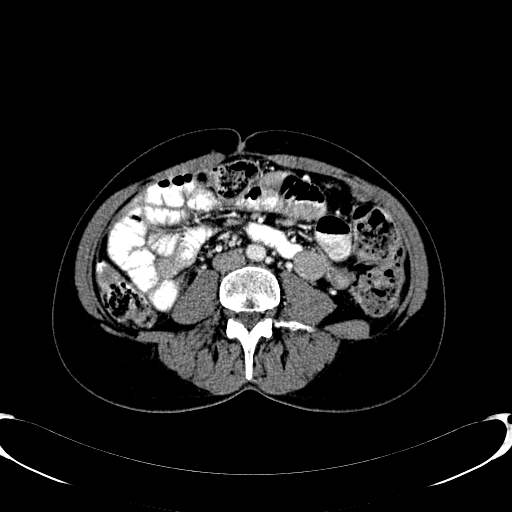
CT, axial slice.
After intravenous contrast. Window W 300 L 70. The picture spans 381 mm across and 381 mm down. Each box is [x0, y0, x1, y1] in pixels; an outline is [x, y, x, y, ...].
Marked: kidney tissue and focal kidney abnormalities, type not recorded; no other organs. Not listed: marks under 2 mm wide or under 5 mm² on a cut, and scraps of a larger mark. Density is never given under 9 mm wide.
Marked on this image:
The slice lies below the level of the kidneys, by less than 3 cm; no kidney tissue is cut.